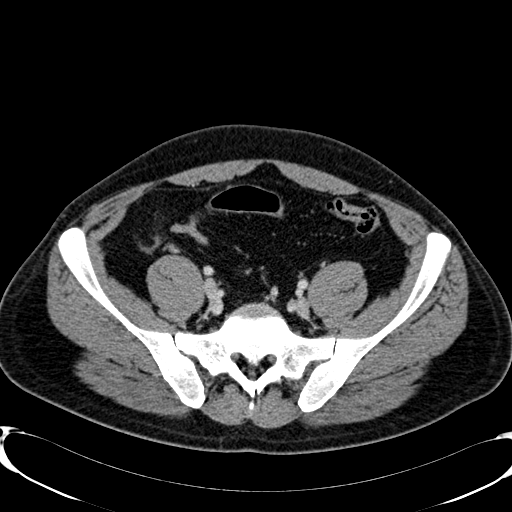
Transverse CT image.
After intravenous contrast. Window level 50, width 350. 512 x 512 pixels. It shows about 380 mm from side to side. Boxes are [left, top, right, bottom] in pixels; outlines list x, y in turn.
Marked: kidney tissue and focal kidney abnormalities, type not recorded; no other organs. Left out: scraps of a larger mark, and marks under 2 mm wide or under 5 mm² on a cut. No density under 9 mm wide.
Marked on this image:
This slice is roughly 12 cm below the level of the kidneys and shows no kidney.